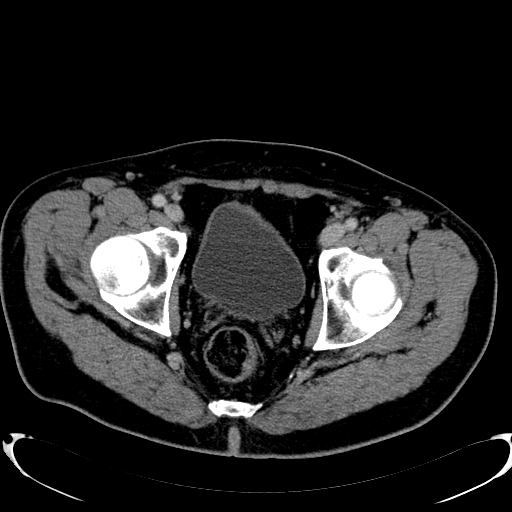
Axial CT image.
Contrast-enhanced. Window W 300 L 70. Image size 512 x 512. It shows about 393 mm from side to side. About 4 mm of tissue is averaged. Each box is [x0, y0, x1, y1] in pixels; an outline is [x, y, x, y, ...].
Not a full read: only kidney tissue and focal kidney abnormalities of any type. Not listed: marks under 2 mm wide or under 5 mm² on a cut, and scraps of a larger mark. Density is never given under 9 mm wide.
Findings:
This slice is about 15 cm below the level of the kidneys and shows no kidney.